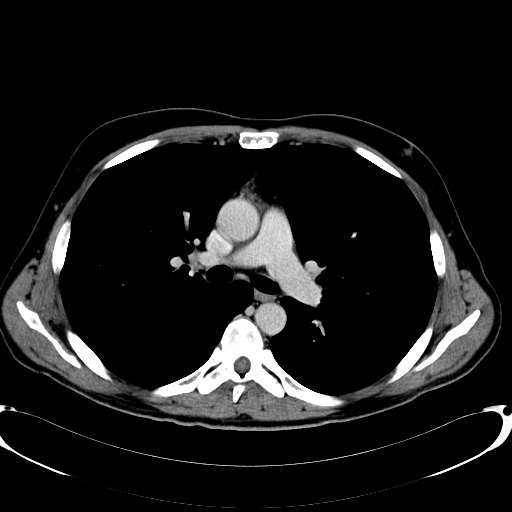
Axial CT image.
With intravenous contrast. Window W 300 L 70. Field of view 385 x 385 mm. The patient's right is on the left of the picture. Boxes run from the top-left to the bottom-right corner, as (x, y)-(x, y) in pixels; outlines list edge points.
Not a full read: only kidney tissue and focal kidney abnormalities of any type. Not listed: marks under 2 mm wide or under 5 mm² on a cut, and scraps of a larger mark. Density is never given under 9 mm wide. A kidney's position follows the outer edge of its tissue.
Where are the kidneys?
This slice is roughly 18 cm above the level of the kidneys and shows no kidney.
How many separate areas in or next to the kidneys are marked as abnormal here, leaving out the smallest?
None.